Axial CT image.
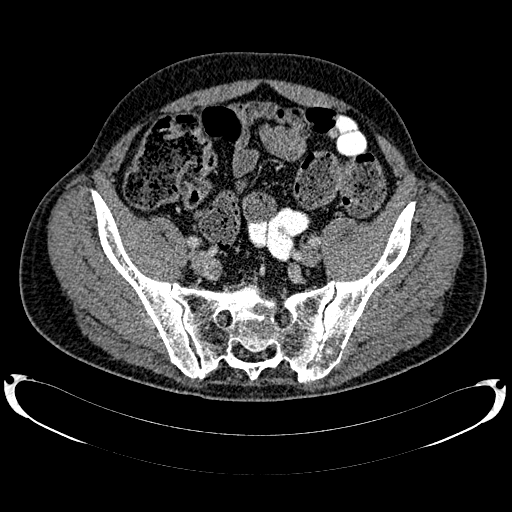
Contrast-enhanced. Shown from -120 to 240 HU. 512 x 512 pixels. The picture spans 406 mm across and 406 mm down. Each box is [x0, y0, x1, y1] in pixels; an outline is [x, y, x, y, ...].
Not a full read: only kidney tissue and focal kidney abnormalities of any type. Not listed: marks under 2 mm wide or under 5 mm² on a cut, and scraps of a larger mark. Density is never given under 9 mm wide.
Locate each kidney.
The slice lies below the level of the kidneys, by about 10 cm; no kidney tissue is cut.
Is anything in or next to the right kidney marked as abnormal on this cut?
No.
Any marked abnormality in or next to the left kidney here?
No.